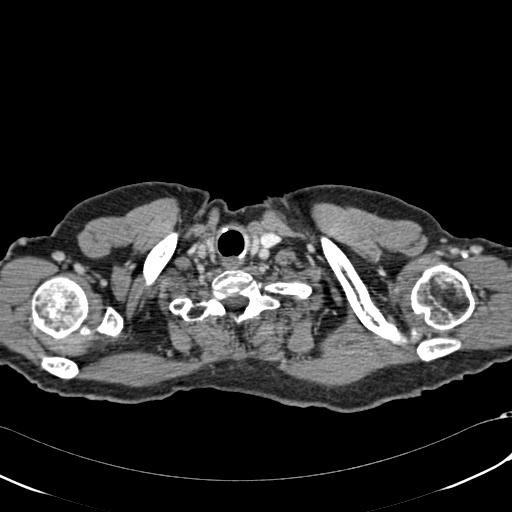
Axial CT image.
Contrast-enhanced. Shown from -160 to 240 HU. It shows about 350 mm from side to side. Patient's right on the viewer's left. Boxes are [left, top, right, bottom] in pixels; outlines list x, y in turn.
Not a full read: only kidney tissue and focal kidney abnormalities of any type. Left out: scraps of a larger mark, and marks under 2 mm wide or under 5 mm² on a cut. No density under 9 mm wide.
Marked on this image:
No kidney is on this slice, which lies roughly 27 cm above the level of the kidneys.